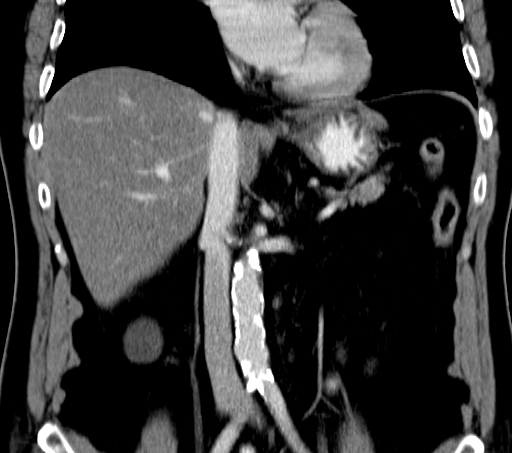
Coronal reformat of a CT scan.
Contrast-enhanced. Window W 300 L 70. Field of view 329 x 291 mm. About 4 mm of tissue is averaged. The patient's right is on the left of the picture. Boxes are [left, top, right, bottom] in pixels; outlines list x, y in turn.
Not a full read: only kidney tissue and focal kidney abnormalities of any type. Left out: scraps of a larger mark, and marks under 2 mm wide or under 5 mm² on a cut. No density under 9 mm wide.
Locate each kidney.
On the right, this cut meets only the focal lesion; it joins the kidney tissue on other slices. No left kidney on this image.
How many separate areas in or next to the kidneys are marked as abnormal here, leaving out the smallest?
One.
- 30 by 25 mm focal lesion of the right kidney, outline [139, 319, 150, 319, 154, 324, 159, 327, 162, 336, 162, 348, 160, 354, 156, 360, 147, 364, 134, 363, 129, 360, 124, 349, 124, 338, 126, 330, 130, 325]; mean about 10 HU, near water density.